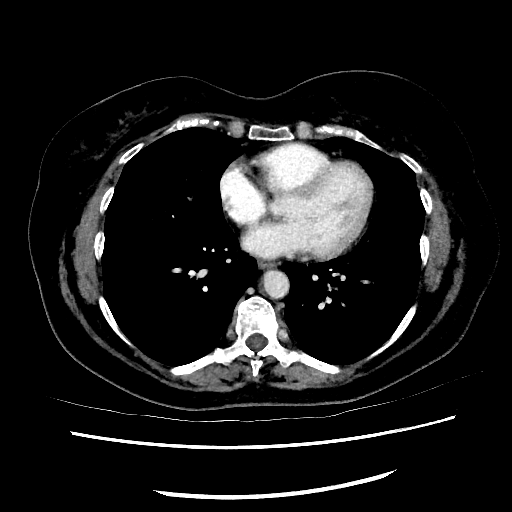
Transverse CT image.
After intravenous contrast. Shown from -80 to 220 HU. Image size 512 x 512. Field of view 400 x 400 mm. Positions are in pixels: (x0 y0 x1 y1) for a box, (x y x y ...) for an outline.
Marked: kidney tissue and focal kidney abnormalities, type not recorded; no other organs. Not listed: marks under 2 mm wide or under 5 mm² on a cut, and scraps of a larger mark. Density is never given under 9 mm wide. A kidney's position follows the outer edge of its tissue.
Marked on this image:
No kidney is on this slice, which lies about 8 cm above the level of the kidneys.